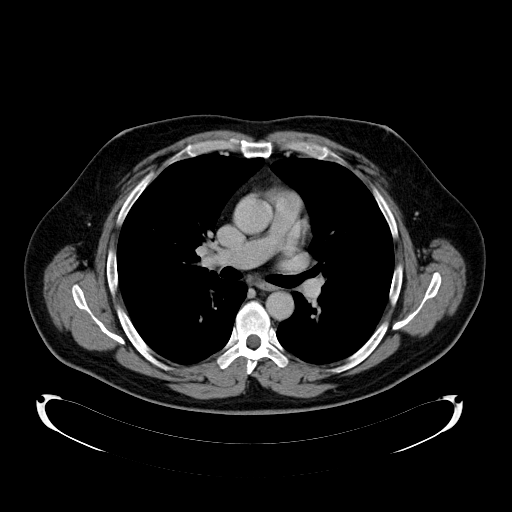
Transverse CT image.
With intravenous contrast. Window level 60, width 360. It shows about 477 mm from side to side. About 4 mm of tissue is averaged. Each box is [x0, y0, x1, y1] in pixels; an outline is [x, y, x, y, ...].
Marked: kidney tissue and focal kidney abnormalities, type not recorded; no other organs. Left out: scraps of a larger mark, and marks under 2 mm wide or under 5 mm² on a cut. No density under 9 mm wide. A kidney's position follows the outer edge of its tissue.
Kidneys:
No kidney is on this slice, which lies roughly 15 cm above the level of the kidneys.